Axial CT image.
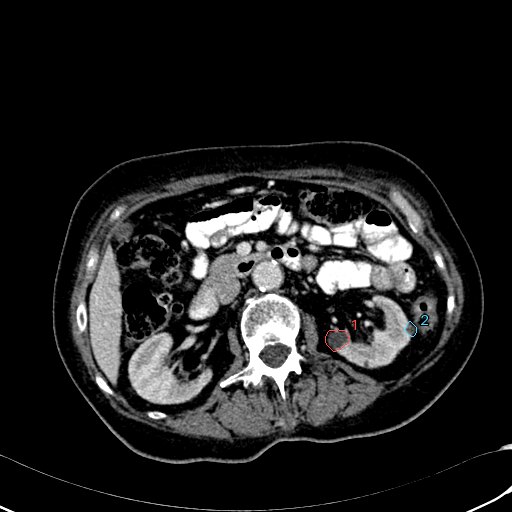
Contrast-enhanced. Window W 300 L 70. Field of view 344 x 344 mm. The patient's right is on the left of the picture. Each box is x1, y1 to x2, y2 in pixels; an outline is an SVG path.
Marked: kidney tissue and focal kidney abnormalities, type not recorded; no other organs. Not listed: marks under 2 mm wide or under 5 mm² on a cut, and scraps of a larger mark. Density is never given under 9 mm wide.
Right kidney tissue: outline M165 332L171 336L172 341L170 347L159 359L164 364L167 373L174 381H191L196 376L203 374L207 370H210L213 373L209 382L195 397L181 404L161 405L159 403L150 402L144 399L134 389L132 382L129 378V362L137 348L149 337Z, cut through its interpolar region. Left kidney tissue: outline M377 296L385 297L395 302L402 309L409 322L406 329L412 336L410 338V342L391 363L380 367H368V363L366 361L364 363V366H360L348 361L336 349L340 348L346 343L349 337L354 342L358 343L370 342L375 337V333L378 330H382L384 328L383 313L375 306L373 302V298Z; the slice crosses its interpolar region.
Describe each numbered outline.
1. The left kidney has a focal abnormality of 14 x 13 mm, medial part, mean about 10 HU, near water density, hypodense to the adjacent parenchyma (110 HU).
2. 8 x 6 mm focal abnormality of the left kidney, lateral part.
Marked but not outlined on the picture:
Left renal focal abnormality, at x1=363 y1=360 x2=369 y2=369; smaller than 5 mm in this plane.